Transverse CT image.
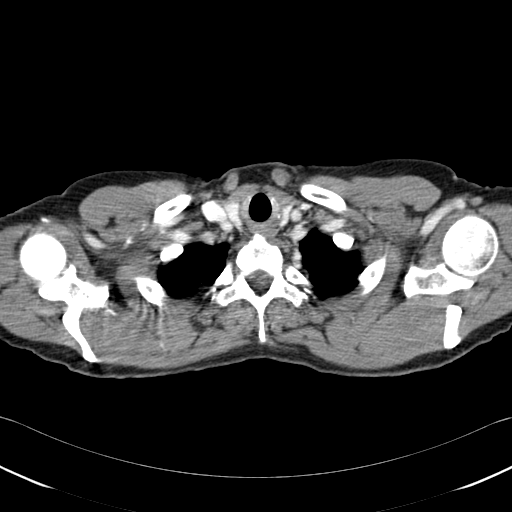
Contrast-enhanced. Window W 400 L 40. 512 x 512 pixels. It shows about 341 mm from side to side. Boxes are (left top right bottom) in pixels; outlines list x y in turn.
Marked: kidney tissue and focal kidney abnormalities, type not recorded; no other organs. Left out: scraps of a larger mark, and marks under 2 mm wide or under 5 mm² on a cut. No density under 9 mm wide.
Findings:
This slice is about 22 cm above the level of the kidneys and shows no kidney.